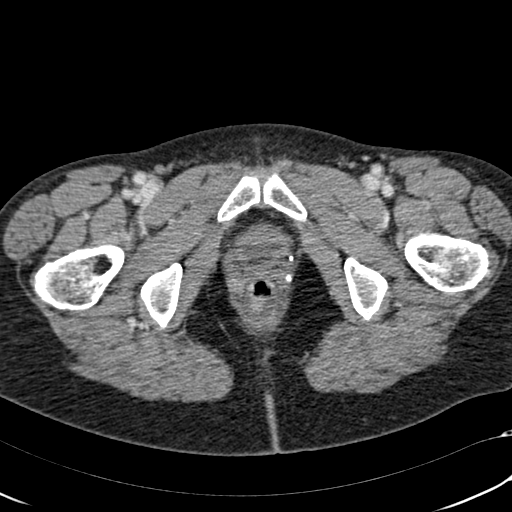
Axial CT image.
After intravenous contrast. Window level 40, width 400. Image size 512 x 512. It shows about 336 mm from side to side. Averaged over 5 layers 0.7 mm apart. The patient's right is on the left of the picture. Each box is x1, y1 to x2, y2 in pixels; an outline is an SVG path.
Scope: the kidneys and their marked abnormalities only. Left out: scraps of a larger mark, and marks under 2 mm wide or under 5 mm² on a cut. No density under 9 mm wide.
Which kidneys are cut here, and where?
The slice lies below the level of the kidneys, by about 19 cm; no kidney tissue is cut.
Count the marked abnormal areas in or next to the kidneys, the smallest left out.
None.